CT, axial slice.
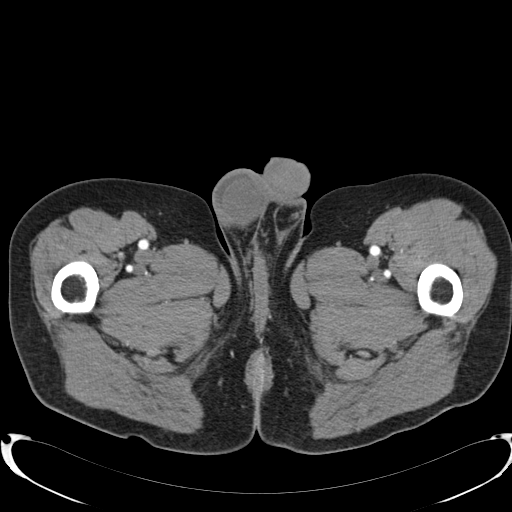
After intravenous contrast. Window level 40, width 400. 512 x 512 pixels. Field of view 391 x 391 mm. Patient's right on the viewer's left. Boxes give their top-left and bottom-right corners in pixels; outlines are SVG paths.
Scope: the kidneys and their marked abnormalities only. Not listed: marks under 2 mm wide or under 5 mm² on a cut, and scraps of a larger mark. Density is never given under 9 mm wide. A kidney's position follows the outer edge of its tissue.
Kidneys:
The slice lies below the level of the kidney, by roughly 25 cm; no kidney tissue is cut.